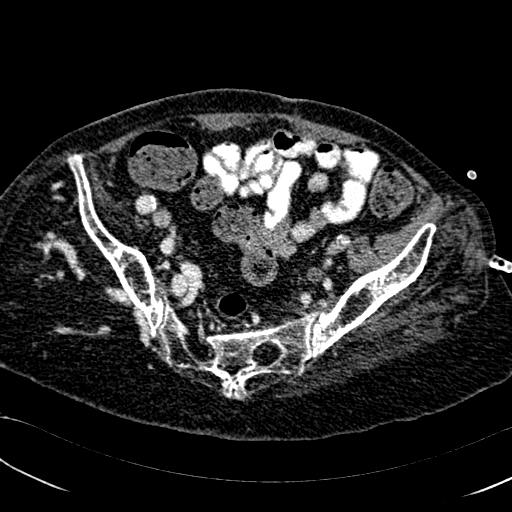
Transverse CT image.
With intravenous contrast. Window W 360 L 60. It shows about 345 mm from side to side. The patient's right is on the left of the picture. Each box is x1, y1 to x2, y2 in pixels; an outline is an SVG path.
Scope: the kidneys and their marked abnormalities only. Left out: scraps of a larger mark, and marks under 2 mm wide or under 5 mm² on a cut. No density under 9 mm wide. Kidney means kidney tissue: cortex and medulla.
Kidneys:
No kidney is on this slice, which lies roughly 12 cm below the level of the kidney.